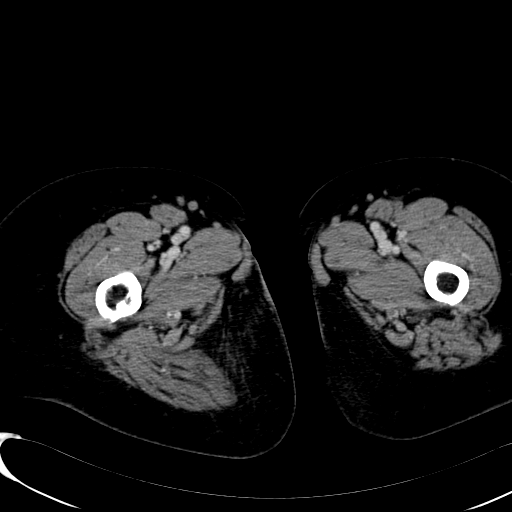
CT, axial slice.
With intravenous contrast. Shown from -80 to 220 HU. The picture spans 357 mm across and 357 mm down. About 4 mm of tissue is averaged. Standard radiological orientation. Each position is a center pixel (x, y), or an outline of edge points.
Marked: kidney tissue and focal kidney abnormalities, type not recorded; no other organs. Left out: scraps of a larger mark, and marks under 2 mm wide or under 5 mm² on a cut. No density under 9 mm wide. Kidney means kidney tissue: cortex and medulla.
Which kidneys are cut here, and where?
The slice lies below the level of the kidneys, by about 24 cm; no kidney tissue is cut.
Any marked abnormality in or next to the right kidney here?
No.
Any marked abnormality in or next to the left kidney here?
No.